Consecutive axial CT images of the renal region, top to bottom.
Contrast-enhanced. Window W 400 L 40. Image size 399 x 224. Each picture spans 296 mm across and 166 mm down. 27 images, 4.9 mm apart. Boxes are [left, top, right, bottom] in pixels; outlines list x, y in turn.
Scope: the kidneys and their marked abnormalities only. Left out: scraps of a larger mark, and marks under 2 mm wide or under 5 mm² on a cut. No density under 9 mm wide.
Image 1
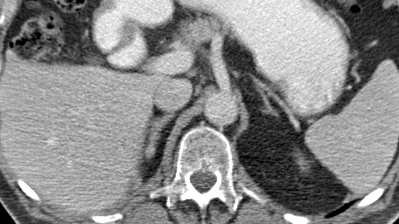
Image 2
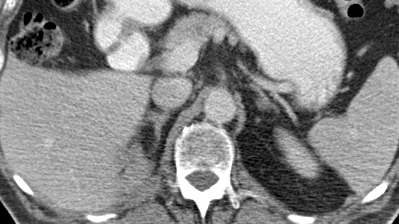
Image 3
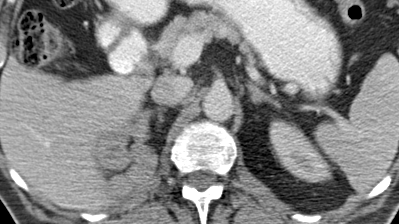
Left kidney: first seen on image 2. On image 2, left kidney [278, 130, 319, 179]. No focal lesion is marked on images 1 to 3.
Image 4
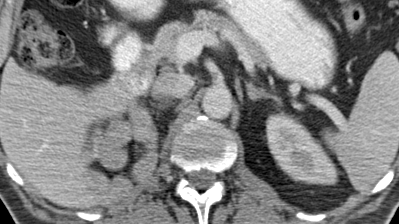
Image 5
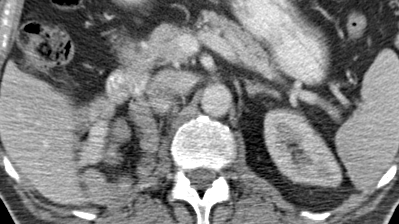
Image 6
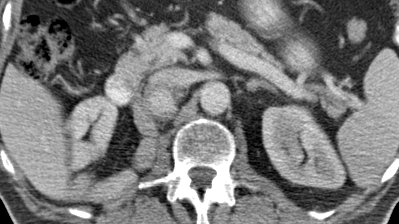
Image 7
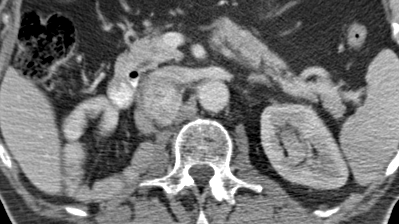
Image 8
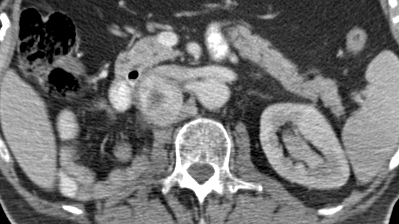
The right kidney comes into view on image 5. Image 8: right kidney [135, 73, 185, 126] and left kidney [259, 101, 352, 191]. No focal lesion is marked on images 4 to 8.
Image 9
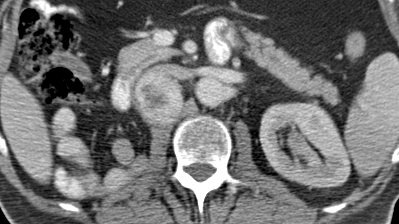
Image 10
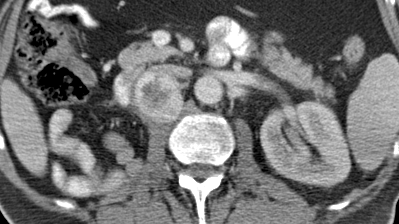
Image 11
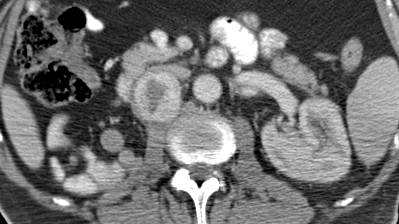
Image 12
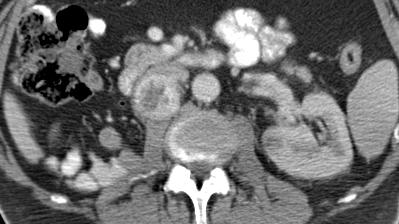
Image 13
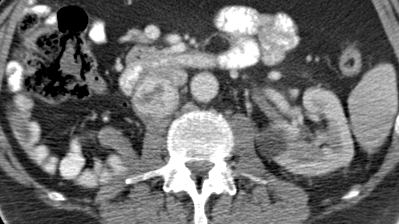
Image 11: right kidney [131, 70, 183, 124] and left kidney [260, 97, 353, 185]. The left kidney shows a focal lesion that goes on past image 13.
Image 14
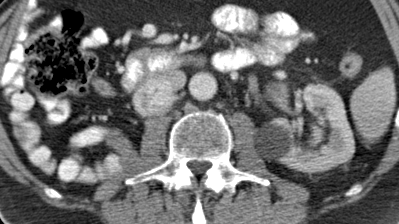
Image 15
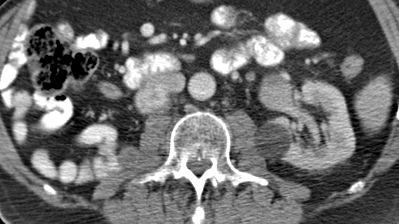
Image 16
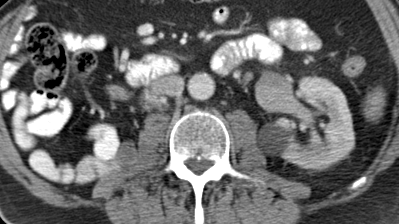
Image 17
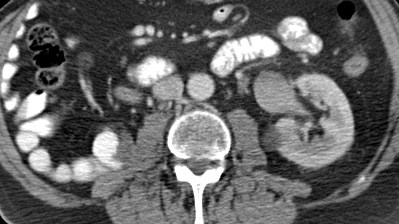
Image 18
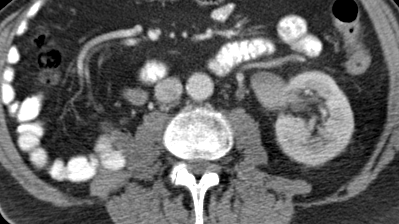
On image 17, left kidney outline [313, 74, 327, 76, 336, 83, 343, 93, 346, 95, 347, 100, 350, 103, 352, 116, 354, 118, 354, 141, 351, 148, 338, 160, 322, 168, 305, 168, 290, 161, 283, 156, 278, 150, 283, 142, 283, 137, 279, 130, 273, 124, 282, 118, 294, 119, 299, 125, 299, 135, 309, 143, 315, 138, 322, 138, 325, 135, 327, 119, 329, 117, 329, 110, 326, 104, 320, 101, 314, 102, 309, 97, 304, 95, 309, 95, 310, 93, 307, 91, 300, 91, 300, 89, 297, 87, 295, 82, 302, 75]. 30 by 28 mm focal lesion of the left kidney, medial middle third, seen from image 12 to 17; on image 14 it is at [251, 122, 292, 161]; attenuation near -20 HU, hypodense to the adjacent parenchyma (70 HU). Right kidney: last seen on image 16.
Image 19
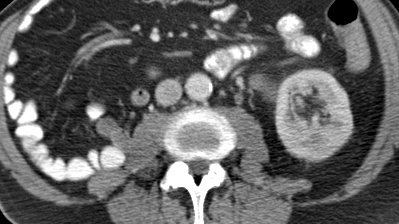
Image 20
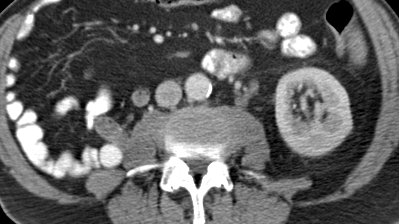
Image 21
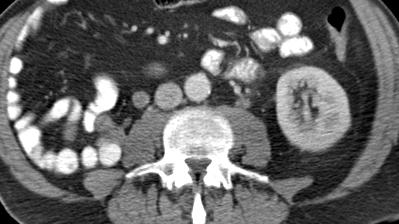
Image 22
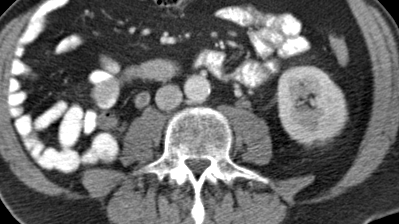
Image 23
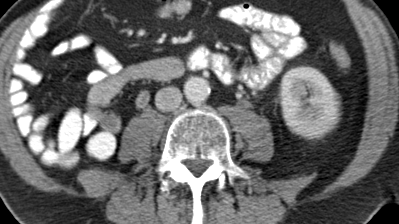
On image 22, left kidney [276, 64, 349, 148]. No focal lesion is marked on images 19 to 23.
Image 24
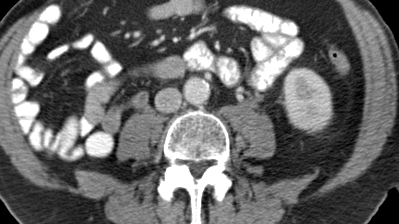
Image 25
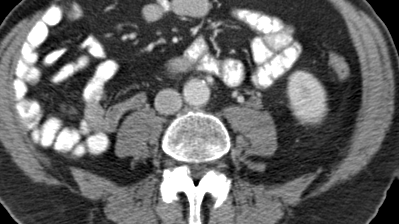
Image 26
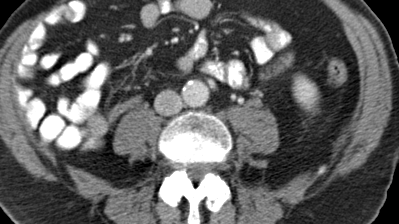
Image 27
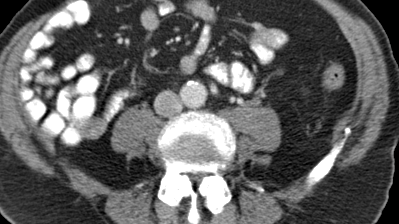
On image 24, left kidney [282, 66, 335, 135]. No focal lesion is marked on images 24 to 27. Left kidney: last seen on image 26.
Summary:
Right kidney: no marked focal lesions; the outlined structure lies near the midline and may not be kidney.
Left kidney: about 14 cm long, about 240 mL of kidney tissue, one marked focal lesion.